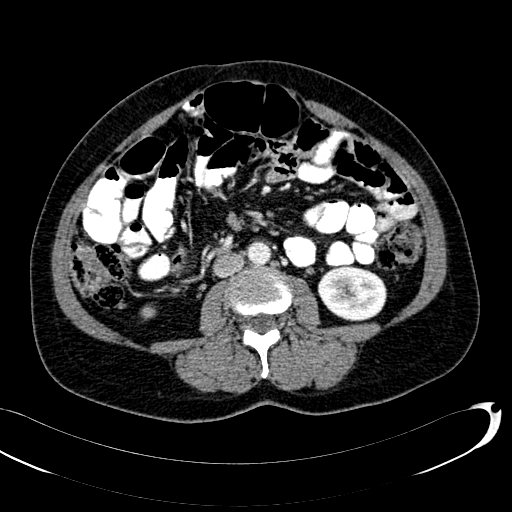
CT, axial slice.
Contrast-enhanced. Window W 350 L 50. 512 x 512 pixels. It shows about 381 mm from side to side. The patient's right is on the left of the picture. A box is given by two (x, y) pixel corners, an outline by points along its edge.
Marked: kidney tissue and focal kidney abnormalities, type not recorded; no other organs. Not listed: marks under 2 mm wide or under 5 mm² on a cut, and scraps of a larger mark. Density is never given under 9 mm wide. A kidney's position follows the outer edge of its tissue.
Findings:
Right kidney tissue: (140, 304)-(158, 319). Left kidney tissue: outline (343, 267) (356, 267) (358, 269) (370, 271) (382, 280) (384, 287) (386, 288) (386, 300) (384, 301) (382, 309) (375, 316) (367, 318) (366, 320) (348, 320) (347, 318) (341, 317) (338, 314) (333, 313) (325, 305) (323, 299) (318, 293) (318, 285) (320, 284) (321, 278) (328, 271), cut through its lower pole.
No focal abnormality is marked in either kidney on this image.